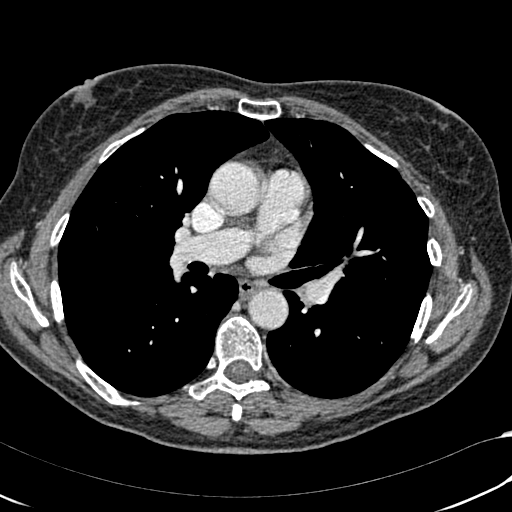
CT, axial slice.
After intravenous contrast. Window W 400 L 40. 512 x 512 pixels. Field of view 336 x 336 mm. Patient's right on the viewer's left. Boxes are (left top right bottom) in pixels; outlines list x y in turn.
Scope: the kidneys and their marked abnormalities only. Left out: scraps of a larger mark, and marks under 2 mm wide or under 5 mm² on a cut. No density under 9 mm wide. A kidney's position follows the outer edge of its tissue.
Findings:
The slice lies above the level of the kidneys, by roughly 14 cm; no kidney tissue is cut.